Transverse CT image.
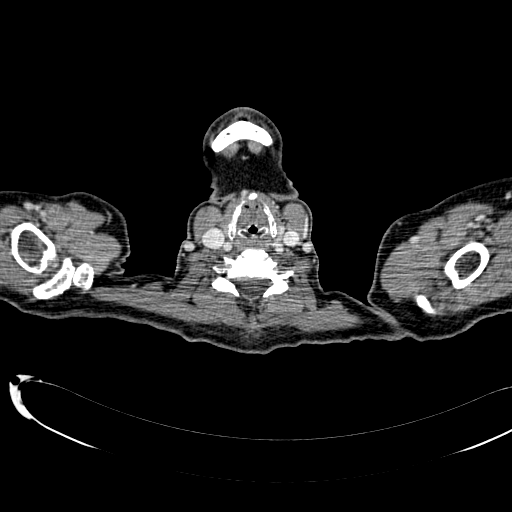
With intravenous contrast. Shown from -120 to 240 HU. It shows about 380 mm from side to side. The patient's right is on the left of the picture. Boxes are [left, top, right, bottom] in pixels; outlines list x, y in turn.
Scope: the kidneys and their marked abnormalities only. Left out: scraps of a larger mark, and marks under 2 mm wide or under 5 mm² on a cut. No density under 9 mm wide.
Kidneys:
This slice is roughly 28 cm above the level of the kidneys and shows no kidney.